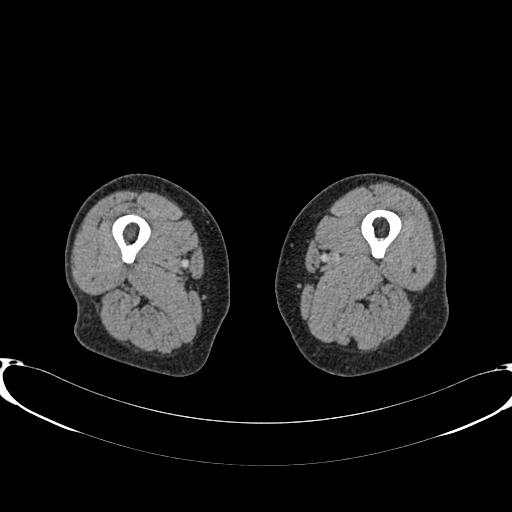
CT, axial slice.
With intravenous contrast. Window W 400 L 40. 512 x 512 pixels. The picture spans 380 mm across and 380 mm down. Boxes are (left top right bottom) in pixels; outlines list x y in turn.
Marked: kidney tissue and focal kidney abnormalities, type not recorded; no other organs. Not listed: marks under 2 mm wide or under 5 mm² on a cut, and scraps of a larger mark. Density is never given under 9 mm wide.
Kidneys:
No kidney is on this slice, which lies roughly 37 cm below the level of the kidneys.